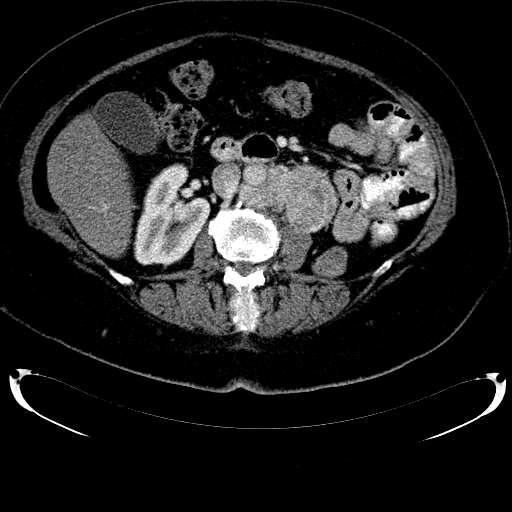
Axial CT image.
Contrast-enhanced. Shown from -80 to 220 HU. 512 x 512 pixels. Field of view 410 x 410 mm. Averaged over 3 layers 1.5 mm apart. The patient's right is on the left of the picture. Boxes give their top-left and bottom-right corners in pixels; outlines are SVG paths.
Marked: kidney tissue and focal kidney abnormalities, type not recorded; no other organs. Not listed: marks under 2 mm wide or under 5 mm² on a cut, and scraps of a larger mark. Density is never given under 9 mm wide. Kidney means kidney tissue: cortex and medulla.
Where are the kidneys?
Right kidney tissue: x1=133 y1=164 x2=211 y2=266. There is no left kidney.
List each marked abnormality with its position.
The right kidney shows no marked lesion here.